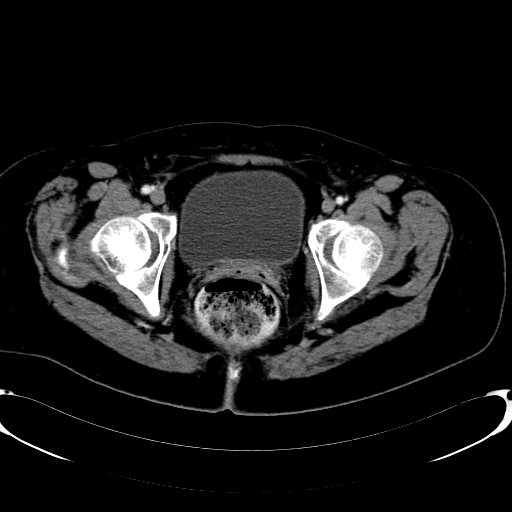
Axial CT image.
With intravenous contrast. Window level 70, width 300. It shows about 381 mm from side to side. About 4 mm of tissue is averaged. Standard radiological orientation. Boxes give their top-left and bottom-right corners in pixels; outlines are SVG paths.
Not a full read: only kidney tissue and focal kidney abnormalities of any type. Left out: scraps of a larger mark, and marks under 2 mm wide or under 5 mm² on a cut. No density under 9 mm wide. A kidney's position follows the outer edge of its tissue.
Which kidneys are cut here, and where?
The slice lies below the level of the kidneys, by about 16 cm; no kidney tissue is cut.
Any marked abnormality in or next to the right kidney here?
No.
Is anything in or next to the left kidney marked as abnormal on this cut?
No.